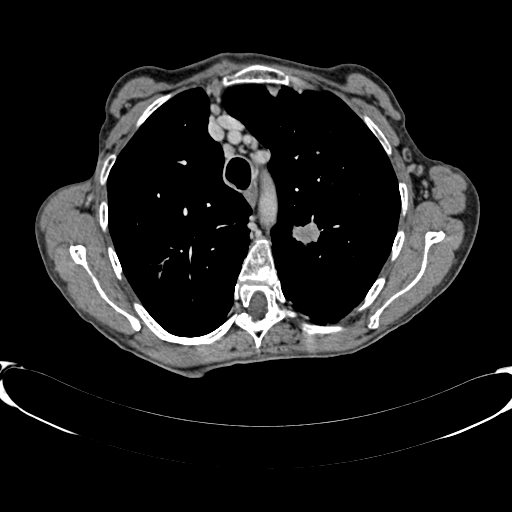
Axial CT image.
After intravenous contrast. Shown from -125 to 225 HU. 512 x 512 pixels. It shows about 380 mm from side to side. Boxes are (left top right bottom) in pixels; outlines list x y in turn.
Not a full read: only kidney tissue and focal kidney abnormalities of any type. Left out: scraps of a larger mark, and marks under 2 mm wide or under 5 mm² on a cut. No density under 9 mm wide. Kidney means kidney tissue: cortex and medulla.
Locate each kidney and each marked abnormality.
No kidney is on this slice, which lies roughly 17 cm above the level of the kidneys.